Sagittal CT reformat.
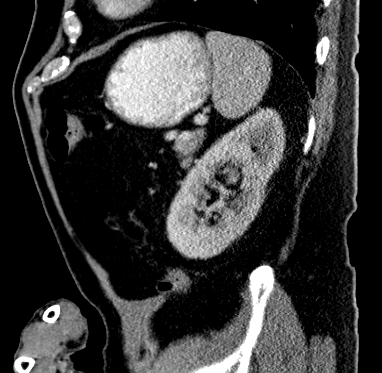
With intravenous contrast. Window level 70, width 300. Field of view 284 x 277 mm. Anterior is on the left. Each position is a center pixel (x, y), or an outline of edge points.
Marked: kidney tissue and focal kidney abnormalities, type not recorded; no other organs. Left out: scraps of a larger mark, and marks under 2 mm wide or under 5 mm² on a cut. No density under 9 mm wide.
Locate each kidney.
Left kidney tissue: outline (264, 109) (271, 109) (277, 112) (279, 115) (283, 129) (286, 134) (286, 143) (284, 147) (283, 157) (265, 191) (263, 203) (258, 215) (246, 232) (222, 253) (207, 259) (188, 258) (183, 256) (171, 243) (167, 234) (167, 217) (173, 200) (190, 170) (194, 167) (207, 150) (223, 136) (238, 127) (252, 115).
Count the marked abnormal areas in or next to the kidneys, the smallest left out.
None.
The left kidney shows no marked lesion here.